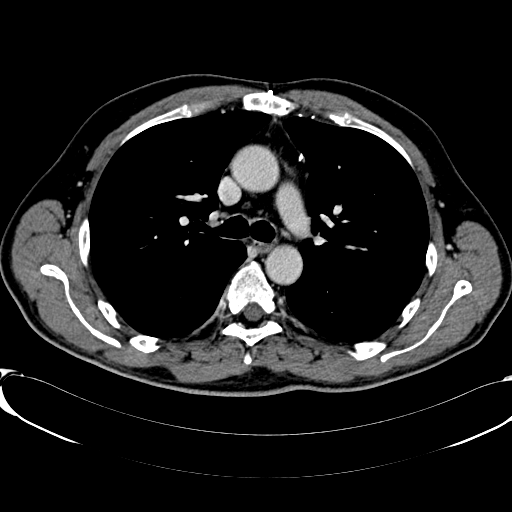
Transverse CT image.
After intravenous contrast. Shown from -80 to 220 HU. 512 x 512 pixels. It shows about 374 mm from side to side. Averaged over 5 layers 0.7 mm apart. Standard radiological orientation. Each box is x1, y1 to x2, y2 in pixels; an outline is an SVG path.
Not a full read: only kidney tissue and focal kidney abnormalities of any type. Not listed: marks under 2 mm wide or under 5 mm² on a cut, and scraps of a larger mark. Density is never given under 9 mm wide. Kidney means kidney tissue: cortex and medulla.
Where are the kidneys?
The slice lies above the level of the kidneys, by roughly 16 cm; no kidney tissue is cut.
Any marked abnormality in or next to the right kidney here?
No.
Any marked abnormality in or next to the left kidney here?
No.